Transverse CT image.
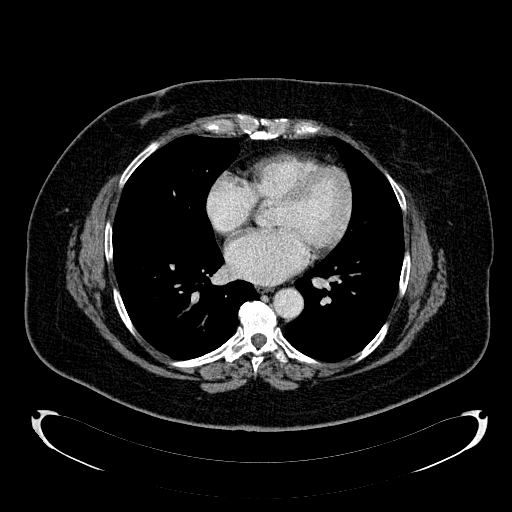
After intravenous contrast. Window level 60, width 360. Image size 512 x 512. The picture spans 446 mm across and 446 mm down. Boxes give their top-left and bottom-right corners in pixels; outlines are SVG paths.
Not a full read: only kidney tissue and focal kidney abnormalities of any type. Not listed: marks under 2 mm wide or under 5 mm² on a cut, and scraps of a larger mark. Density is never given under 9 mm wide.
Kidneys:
The slice lies above the level of the kidneys, by roughly 12 cm; no kidney tissue is cut.